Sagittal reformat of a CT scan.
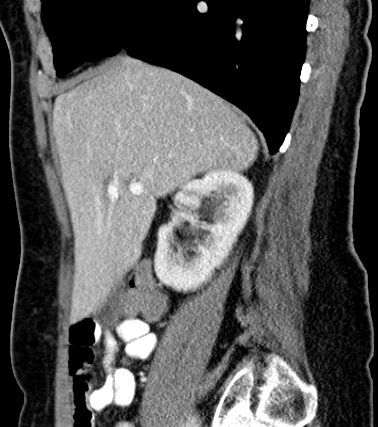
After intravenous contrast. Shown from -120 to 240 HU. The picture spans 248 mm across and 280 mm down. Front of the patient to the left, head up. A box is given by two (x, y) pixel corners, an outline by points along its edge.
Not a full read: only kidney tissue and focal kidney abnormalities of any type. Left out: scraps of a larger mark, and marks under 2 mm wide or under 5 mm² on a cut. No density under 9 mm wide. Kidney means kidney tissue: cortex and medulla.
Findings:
Right kidney tissue: outline (213, 170) (228, 170) (235, 172) (245, 176) (251, 182) (253, 186) (254, 198) (252, 212) (236, 242) (231, 248) (229, 254) (212, 278) (204, 285) (192, 291) (177, 291) (165, 285) (156, 274) (154, 262) (157, 251) (159, 229) (162, 225) (169, 225) (171, 228) (171, 247) (174, 250) (184, 250) (191, 257) (194, 255) (193, 250) (198, 246) (199, 240) (203, 235) (202, 225) (212, 220) (214, 212) (214, 199) (212, 195) (209, 195) (203, 199) (197, 208) (187, 209) (181, 209) (177, 206) (176, 199) (183, 185) (190, 181) (200, 179) (206, 173).
No abnormality is recorded in the right kidney on this cut.